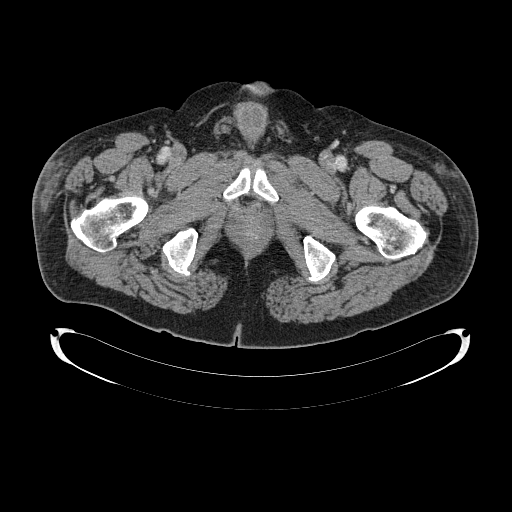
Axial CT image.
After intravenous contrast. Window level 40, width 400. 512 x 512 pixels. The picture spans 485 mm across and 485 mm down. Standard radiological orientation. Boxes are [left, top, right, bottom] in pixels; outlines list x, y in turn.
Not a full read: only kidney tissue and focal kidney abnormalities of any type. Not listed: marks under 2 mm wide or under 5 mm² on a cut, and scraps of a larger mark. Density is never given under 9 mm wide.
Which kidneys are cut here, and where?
The slice lies below the level of the kidneys, by roughly 19 cm; no kidney tissue is cut.
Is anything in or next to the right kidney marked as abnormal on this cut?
No.
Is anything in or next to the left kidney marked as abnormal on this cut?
No.